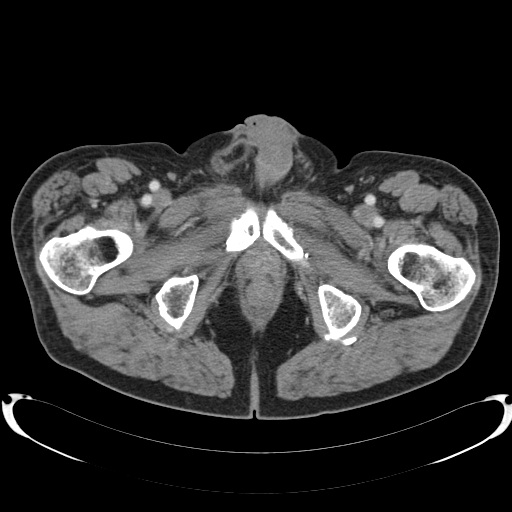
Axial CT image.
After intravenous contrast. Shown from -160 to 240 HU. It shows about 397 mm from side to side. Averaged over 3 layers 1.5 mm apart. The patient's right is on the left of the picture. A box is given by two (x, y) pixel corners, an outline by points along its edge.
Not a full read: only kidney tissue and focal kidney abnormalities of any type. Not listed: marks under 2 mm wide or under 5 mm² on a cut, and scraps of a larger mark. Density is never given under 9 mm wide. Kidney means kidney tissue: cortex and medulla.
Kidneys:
This slice is roughly 20 cm below the level of the kidneys and shows no kidney.